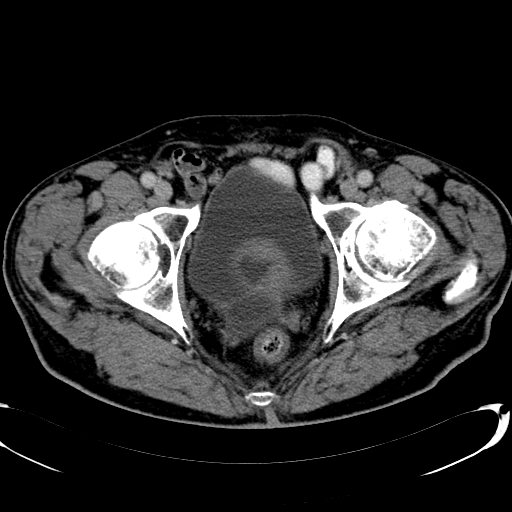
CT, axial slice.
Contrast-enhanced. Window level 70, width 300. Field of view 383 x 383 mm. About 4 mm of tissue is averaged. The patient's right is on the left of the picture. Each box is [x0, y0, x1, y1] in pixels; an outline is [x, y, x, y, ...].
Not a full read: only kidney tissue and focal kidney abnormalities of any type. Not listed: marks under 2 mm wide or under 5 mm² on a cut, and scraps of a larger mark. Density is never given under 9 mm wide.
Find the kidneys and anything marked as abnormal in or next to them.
This slice is about 10 cm below the level of the kidneys and shows no kidney.